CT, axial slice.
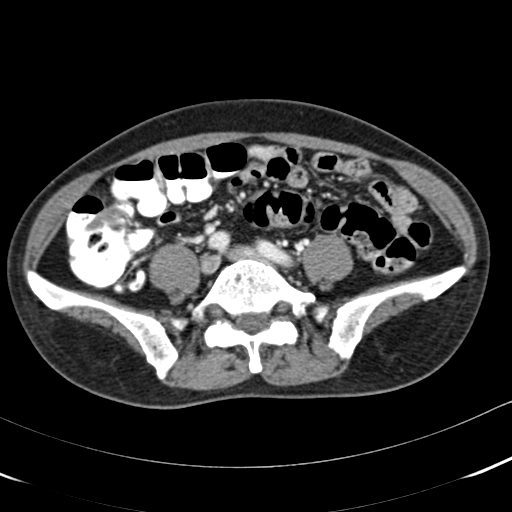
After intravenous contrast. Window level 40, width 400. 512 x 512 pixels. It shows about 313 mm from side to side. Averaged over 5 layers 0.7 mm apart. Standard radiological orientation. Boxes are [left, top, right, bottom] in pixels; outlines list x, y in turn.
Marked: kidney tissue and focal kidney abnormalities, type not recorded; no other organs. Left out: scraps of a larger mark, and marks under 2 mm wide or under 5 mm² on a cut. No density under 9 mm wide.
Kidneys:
The slice lies below the level of the kidneys, by roughly 6 cm; no kidney tissue is cut.